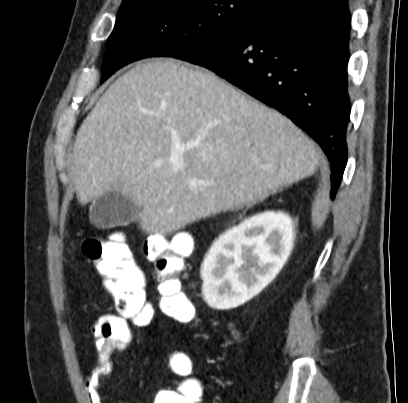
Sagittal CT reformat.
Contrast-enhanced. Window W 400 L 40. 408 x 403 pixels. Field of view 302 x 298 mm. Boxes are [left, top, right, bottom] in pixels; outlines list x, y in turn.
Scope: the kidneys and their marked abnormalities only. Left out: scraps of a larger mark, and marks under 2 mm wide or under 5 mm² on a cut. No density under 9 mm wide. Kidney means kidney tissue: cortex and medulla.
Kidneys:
Right kidney tissue: [199, 210, 297, 312].
[{"finding": "mass next to the right kidney", "notes": "seen only at its margin on this cut; probably adrenal", "location": "[241, 193, 266, 206]"}]